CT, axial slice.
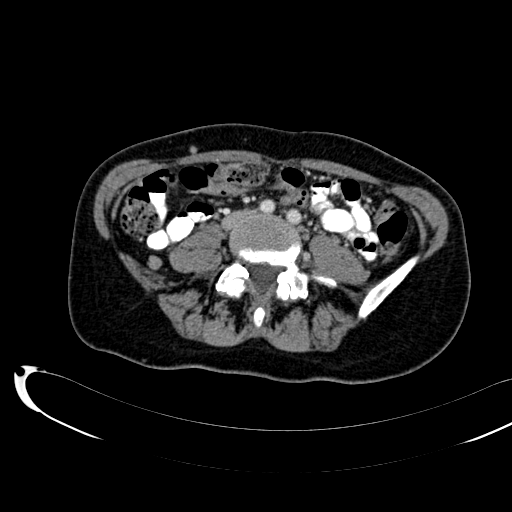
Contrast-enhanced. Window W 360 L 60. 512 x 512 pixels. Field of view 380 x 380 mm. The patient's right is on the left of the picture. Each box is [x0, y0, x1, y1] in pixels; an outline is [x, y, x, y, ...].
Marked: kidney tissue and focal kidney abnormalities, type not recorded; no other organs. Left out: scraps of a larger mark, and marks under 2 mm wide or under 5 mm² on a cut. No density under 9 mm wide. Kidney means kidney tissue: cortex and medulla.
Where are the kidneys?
The slice lies below the level of the kidneys, by roughly 4 cm; no kidney tissue is cut.
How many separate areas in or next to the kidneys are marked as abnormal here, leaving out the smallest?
None.